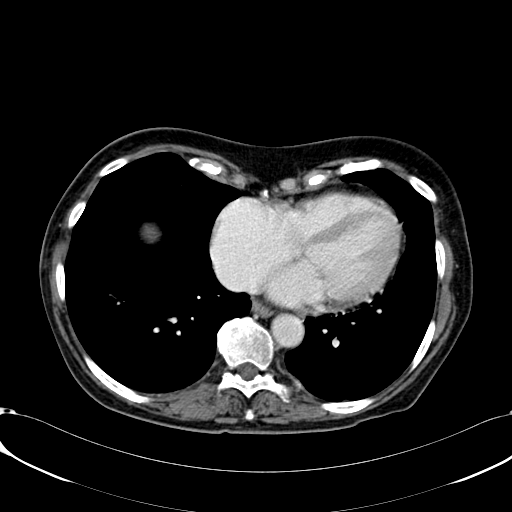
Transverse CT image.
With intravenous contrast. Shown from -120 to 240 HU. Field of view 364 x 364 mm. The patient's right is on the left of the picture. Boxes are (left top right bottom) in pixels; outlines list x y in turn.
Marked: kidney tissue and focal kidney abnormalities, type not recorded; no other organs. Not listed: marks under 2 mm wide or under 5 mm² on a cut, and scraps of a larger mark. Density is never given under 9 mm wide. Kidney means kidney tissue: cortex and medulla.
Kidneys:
The slice lies above the level of the kidneys, by about 10 cm; no kidney tissue is cut.